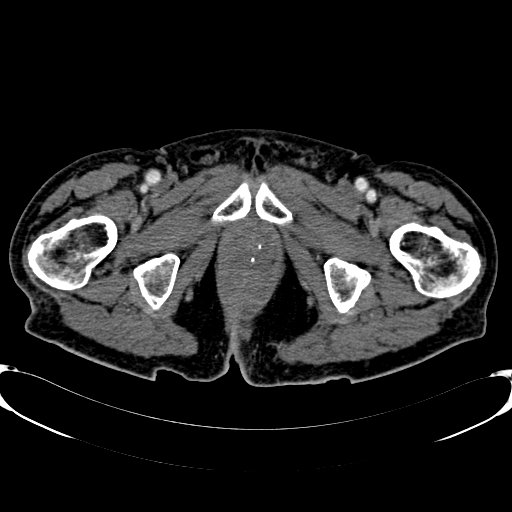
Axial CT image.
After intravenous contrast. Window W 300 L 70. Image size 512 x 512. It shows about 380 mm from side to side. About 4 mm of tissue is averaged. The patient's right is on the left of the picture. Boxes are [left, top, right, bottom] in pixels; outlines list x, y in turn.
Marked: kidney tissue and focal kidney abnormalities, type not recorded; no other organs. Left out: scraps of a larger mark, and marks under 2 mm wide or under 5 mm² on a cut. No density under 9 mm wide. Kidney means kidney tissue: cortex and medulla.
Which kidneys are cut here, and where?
No kidney is on this slice, which lies roughly 24 cm below the level of the kidneys.
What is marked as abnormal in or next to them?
None.